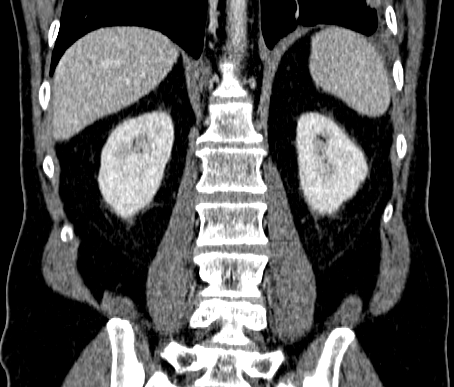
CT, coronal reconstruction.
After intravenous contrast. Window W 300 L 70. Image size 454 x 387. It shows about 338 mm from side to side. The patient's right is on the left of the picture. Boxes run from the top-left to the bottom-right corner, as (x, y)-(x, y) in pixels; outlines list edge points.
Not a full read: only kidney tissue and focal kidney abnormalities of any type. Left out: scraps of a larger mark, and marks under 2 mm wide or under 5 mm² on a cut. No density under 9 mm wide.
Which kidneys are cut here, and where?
Right kidney tissue: outline (154, 112) (167, 113) (172, 121) (172, 127) (174, 130) (174, 141) (172, 143) (171, 155) (163, 172) (160, 185) (148, 208) (140, 212) (130, 220) (121, 216) (115, 210) (113, 210) (102, 197) (98, 189) (100, 158) (102, 156) (102, 152) (105, 148) (105, 145) (109, 140) (109, 137) (119, 125) (121, 125) (129, 117) (138, 117) (144, 113). Left kidney tissue: outline (302, 113) (320, 113) (339, 125) (365, 157) (365, 160) (369, 168) (364, 181) (359, 186) (353, 196) (335, 214) (321, 214) (311, 208) (306, 203) (303, 191) (299, 185) (299, 166) (297, 157) (297, 121).
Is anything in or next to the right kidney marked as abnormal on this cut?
No. No lesion is recorded in the right kidney on this cut.
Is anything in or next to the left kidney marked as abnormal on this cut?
No. No lesion is recorded in the left kidney on this cut.